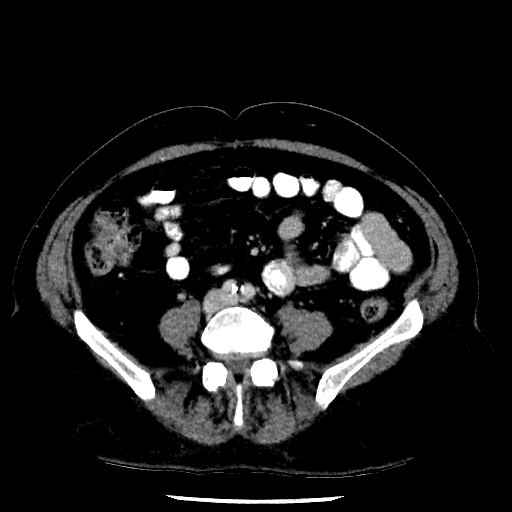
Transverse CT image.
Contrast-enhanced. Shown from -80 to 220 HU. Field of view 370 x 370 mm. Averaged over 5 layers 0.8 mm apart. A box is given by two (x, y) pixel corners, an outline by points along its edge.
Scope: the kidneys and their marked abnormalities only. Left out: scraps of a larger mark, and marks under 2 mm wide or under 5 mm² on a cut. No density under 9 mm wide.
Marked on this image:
No kidney is on this slice, which lies less than 3 cm below the level of the kidneys.